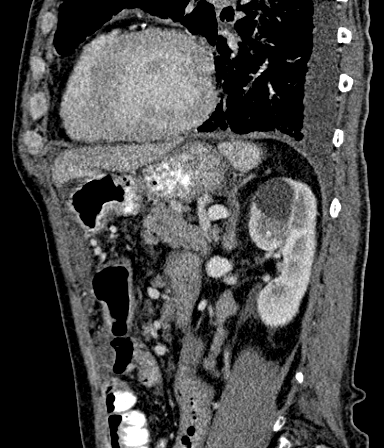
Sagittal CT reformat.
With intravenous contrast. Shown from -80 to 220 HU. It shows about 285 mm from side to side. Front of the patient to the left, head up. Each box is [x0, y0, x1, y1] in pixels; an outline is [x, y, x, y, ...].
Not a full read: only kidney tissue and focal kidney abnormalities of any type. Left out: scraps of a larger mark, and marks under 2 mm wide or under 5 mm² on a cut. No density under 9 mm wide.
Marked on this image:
Left kidney tissue: outline [285, 177, 308, 184, 313, 189, 317, 205, 316, 255, 315, 261, 313, 263, 311, 280, 309, 282, 308, 289, 296, 315, 287, 326, 270, 330, 260, 320, 257, 310, 257, 297, 258, 294, 270, 282, 275, 279, 280, 272, 282, 259, 275, 254, 266, 252, 256, 245, 248, 231, 248, 213, 251, 198, 255, 206, 265, 216, 274, 218, 276, 220, 287, 219, 292, 213, 293, 193, 289, 183, 284, 179].
Focal abnormality of the left kidney, anterior upper pole, 32 x 31 mm, at [252, 176, 294, 221]; about 5 HU inside, near water density, hypodense to the adjacent parenchyma (75 HU).